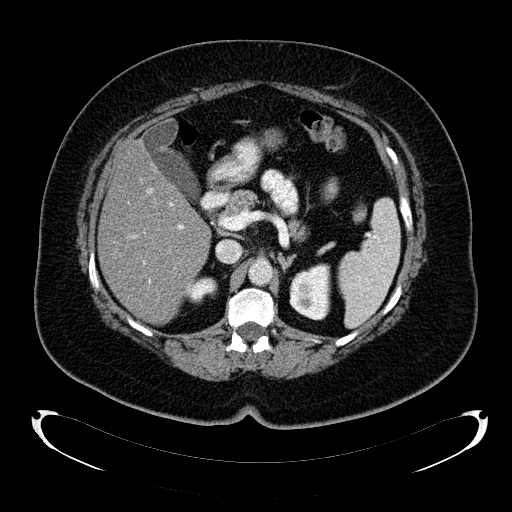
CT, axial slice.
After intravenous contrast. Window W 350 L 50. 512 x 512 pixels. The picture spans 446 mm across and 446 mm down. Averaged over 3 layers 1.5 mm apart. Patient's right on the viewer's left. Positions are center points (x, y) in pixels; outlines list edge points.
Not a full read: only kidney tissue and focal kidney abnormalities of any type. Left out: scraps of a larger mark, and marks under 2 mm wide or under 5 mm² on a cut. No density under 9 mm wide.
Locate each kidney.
Right kidney tissue: outline (203, 279) (211, 279) (215, 282) (216, 285) (215, 292) (212, 294) (205, 295) (201, 301) (194, 301) (189, 296) (189, 288) (191, 288) (197, 282) (199, 282), at the level of its upper pole. Left kidney tissue: outline (318, 265) (328, 266) (328, 310) (324, 318) (320, 320) (314, 320) (301, 315) (292, 307) (292, 305) (290, 304) (290, 292) (292, 291) (293, 280) (297, 274) (308, 271) (312, 267), at the level of its upper pole.
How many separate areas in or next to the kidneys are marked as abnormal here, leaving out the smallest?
One.
- The left kidney has an abnormality of 12 by 10 mm, posteromedial part, at center (306, 302); about 70 HU inside, lower than the kidney tissue beside it (about 170 HU).
No abnormality is recorded in the right kidney on this cut.